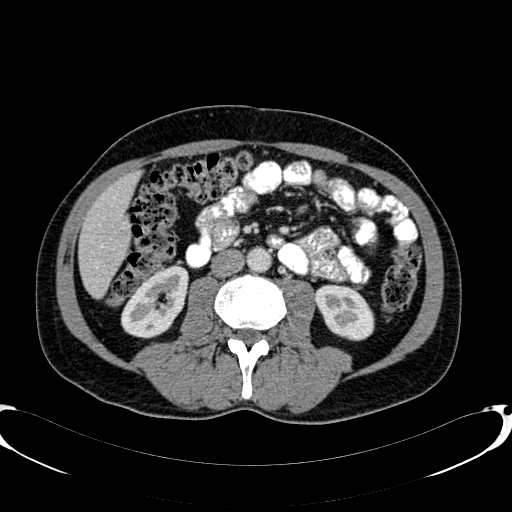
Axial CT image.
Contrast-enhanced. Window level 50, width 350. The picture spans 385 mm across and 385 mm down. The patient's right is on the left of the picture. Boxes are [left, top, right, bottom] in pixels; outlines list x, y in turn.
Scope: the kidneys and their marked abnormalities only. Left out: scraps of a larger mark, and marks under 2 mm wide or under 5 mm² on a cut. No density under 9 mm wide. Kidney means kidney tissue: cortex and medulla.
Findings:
Right kidney tissue: outline [173, 266, 183, 267, 188, 274, 188, 290, 184, 297, 183, 309, 181, 310, 181, 312, 179, 312, 175, 319, 175, 322, 167, 330, 153, 337, 138, 337, 124, 331, 121, 325, 121, 318, 126, 304, 139, 288, 150, 278, 155, 274]. Left kidney tissue: outline [327, 285, 338, 285, 354, 289, 364, 298, 374, 316, 374, 329, 369, 337, 361, 342, 351, 341, 332, 333, 327, 328, 327, 322, 318, 305, 316, 305, 317, 290], at the level of its lower pole.
No abnormality is recorded in either kidney on this cut.